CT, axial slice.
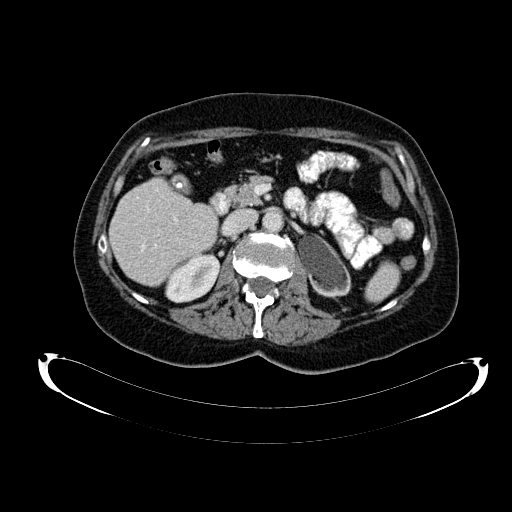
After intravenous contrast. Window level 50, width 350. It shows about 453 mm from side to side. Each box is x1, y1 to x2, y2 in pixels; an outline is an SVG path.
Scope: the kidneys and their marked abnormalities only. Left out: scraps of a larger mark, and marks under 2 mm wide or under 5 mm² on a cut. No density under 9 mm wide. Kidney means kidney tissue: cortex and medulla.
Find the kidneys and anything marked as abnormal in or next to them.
Right kidney tissue: x1=164 y1=253 x2=222 y2=305, cut through its upper pole. Left kidney x1=307 y1=235 x2=354 y2=300; the slice crosses its lower pole.
No focal abnormality is marked in either kidney on this image.